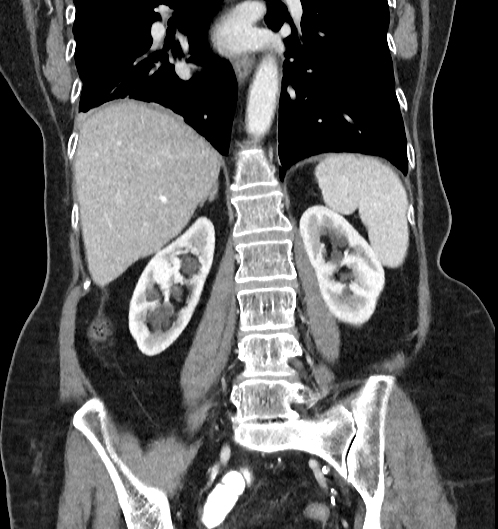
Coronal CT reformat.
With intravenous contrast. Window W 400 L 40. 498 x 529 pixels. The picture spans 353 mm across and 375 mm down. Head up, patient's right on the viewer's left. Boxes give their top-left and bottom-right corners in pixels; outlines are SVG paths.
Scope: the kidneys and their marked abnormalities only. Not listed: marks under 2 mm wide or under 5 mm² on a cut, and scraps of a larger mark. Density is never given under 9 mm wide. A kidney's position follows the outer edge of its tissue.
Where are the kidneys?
Right kidney tissue: x1=126 y1=215 x2=217 y2=358. Left kidney x1=298 y1=203 x2=387 y2=326.
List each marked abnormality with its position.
No focal abnormality is recorded in either kidney on this cut.